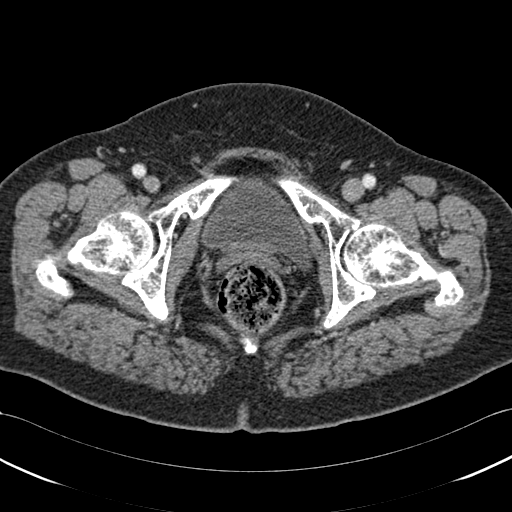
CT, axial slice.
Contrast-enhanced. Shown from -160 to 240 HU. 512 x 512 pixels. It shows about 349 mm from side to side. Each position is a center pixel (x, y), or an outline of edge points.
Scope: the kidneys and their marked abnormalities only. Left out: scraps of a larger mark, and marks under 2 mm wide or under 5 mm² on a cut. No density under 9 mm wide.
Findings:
This slice is roughly 17 cm below the level of the kidneys and shows no kidney.